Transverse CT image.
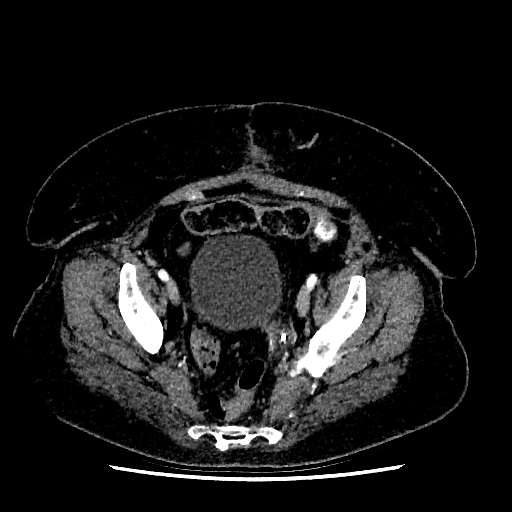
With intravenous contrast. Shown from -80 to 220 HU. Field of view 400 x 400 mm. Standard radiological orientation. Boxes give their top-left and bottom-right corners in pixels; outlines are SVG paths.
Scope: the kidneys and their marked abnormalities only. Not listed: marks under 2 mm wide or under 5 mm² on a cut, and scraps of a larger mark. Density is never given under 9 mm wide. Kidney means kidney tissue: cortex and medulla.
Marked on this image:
The slice lies below the level of the kidneys, by roughly 10 cm; no kidney tissue is cut.